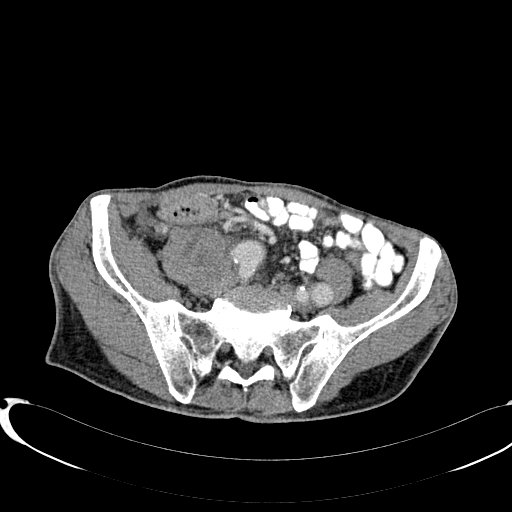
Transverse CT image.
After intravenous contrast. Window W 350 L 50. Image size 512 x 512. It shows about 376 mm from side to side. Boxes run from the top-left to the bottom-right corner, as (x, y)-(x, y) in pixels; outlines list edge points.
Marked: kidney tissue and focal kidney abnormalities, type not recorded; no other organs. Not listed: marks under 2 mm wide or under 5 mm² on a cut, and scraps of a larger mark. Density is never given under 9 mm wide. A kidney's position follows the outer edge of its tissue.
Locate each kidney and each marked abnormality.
The slice lies below the level of the kidneys, by roughly 9 cm; no kidney tissue is cut.